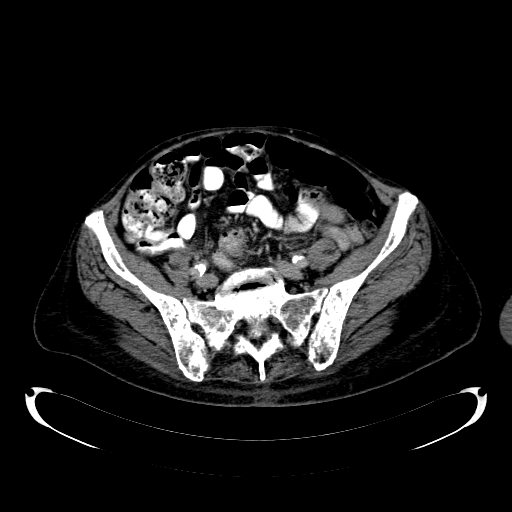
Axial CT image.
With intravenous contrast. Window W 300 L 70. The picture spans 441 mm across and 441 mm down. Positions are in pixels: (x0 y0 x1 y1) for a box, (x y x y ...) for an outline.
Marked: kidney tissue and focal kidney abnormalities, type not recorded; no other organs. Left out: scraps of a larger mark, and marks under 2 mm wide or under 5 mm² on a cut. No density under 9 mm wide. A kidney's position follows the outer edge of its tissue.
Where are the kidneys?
This slice is less than 3 cm below the level of the kidneys and shows no kidney.
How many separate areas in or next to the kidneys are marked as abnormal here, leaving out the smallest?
None.